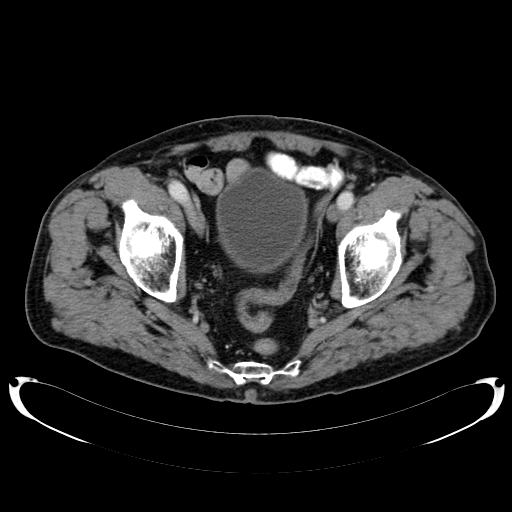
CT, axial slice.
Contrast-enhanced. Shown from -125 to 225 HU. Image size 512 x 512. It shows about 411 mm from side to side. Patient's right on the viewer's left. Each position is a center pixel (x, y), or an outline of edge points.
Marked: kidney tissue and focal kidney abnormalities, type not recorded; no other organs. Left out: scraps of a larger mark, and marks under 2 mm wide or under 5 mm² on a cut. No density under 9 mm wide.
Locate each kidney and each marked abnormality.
No kidney is on this slice, which lies about 12 cm below the level of the kidneys.